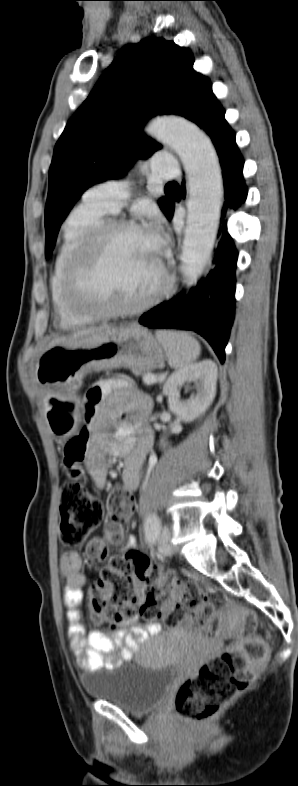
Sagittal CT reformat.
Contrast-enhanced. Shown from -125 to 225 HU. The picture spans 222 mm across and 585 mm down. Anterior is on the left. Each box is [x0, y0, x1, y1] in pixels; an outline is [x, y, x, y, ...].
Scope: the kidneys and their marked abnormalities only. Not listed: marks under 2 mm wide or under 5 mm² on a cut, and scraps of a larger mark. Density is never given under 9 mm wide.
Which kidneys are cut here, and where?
Left kidney tissue: outline [204, 359, 212, 359, 217, 365, 218, 380, 217, 392, 215, 397, 209, 409, 197, 421, 179, 421, 170, 411, 167, 404, 167, 398, 163, 393, 163, 388, 168, 377, 172, 373, 188, 364, 199, 362].
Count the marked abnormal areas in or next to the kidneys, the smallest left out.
None.
The left kidney shows no marked lesion here.